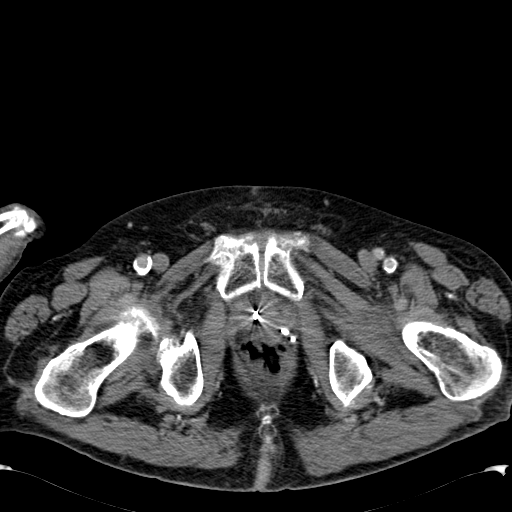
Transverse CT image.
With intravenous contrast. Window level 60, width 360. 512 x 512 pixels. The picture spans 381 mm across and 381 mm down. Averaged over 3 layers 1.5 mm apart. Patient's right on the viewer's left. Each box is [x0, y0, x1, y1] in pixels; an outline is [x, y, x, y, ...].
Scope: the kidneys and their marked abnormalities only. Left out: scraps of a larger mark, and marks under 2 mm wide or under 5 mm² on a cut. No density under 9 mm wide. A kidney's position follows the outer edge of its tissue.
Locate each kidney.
This slice is roughly 21 cm below the level of the kidneys and shows no kidney.
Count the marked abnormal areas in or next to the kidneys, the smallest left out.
None.